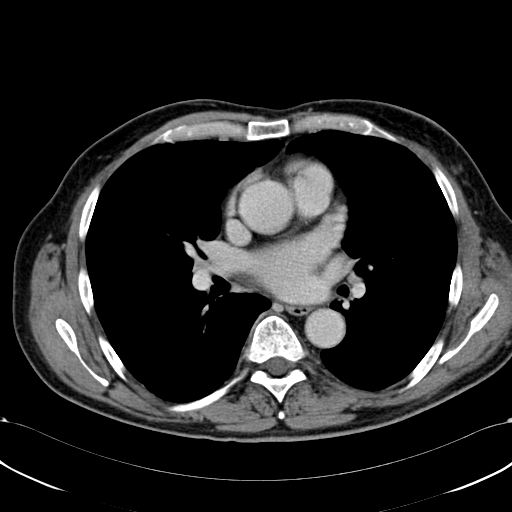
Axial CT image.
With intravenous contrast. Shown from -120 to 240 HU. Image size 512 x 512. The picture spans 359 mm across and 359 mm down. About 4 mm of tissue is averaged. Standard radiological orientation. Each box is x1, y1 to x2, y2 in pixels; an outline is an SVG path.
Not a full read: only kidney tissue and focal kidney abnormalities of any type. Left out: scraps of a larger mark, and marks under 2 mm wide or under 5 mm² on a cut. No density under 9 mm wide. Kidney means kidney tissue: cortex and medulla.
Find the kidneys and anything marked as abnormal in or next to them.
This slice is about 15 cm above the level of the kidneys and shows no kidney.